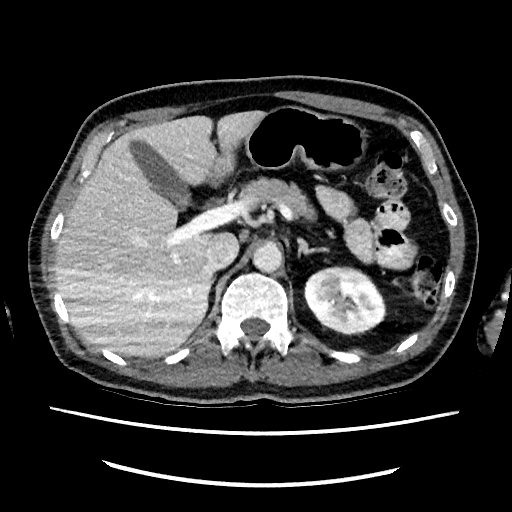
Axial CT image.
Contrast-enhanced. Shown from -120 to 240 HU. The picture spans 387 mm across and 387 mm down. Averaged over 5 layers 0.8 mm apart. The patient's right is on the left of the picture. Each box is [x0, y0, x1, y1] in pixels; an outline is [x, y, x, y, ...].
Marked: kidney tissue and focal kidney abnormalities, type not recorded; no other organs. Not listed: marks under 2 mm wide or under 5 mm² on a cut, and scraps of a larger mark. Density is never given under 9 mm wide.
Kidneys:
The right renal fossa holds no kidney. Left kidney tissue: outline [329, 267, 349, 267, 350, 269, 359, 270, 365, 274, 374, 284, 378, 293, 381, 295, 382, 302, 384, 303, 385, 308, 384, 318, 381, 321, 379, 321, 374, 327, 362, 333, 343, 334, 342, 332, 335, 331, 334, 329, 329, 328, 321, 323, 318, 317, 315, 315, 315, 313, 311, 310, 310, 305, 308, 304, 306, 299, 307, 280, 311, 275, 317, 273, 320, 270, 328, 269], cut through its upper pole.
No focal abnormality is marked in the left kidney on this image.